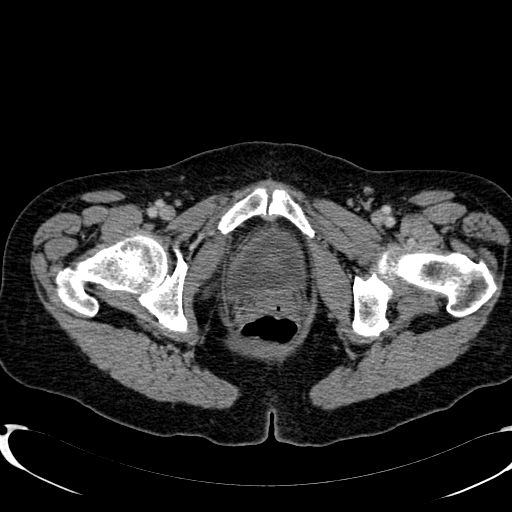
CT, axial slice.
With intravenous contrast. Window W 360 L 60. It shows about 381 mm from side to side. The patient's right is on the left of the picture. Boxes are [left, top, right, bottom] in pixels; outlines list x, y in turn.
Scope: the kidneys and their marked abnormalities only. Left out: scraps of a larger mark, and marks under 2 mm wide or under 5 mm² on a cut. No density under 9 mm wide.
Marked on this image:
This slice is about 18 cm below the level of the kidneys and shows no kidney.